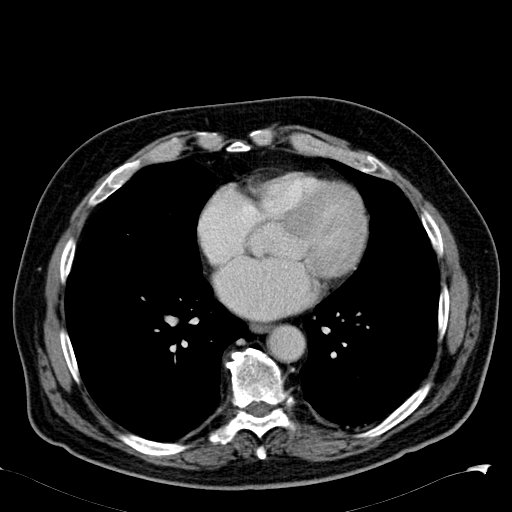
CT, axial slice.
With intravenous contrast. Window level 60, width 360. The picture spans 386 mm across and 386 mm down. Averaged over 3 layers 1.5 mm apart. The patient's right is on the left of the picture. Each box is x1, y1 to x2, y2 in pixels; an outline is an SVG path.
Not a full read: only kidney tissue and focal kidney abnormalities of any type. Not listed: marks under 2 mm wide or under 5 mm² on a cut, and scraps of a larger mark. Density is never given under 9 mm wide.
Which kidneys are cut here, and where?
This slice is roughly 13 cm above the level of the kidney and shows no kidney.
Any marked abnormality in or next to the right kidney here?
No.
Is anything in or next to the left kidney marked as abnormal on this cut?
No.